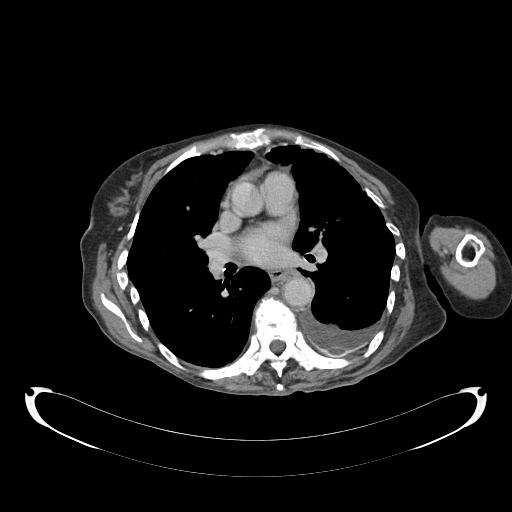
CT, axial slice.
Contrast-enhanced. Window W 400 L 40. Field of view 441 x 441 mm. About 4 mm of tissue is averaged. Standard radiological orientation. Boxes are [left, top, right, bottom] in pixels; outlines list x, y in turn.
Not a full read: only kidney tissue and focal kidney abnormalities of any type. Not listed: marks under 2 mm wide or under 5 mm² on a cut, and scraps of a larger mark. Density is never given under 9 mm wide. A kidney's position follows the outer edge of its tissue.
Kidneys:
The slice lies above the level of the kidneys, by roughly 10 cm; no kidney tissue is cut.